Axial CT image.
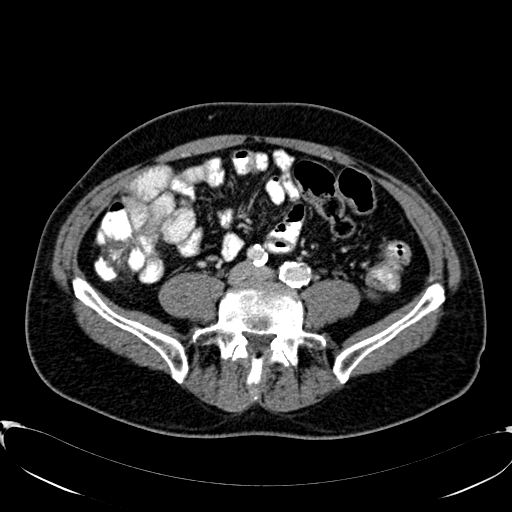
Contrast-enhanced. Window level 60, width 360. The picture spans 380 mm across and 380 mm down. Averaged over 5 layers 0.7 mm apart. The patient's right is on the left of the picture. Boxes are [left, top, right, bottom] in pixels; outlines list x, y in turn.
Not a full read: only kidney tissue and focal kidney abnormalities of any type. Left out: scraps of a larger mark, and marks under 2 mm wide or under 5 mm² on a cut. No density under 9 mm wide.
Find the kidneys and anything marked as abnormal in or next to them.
This slice is about 5 cm below the level of the kidney and shows no kidney.